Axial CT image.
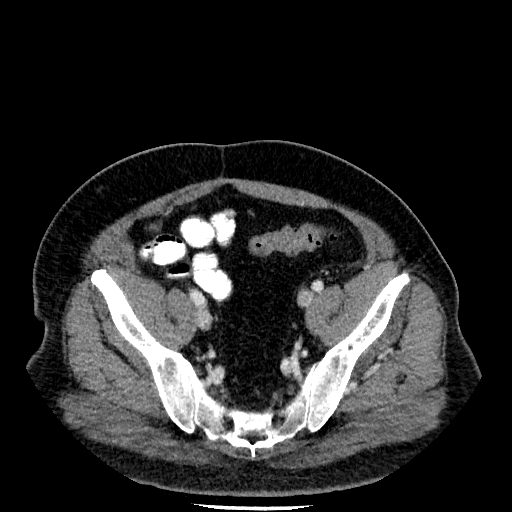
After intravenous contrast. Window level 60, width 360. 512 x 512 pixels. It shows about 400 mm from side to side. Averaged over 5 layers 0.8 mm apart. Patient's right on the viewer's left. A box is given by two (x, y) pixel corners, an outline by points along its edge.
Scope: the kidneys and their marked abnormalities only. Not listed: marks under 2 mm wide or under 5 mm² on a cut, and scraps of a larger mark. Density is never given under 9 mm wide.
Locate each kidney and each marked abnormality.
The slice lies below the level of the kidney, by about 9 cm; no kidney tissue is cut.